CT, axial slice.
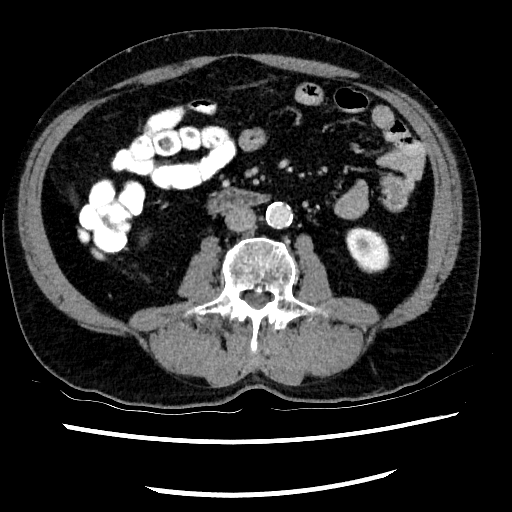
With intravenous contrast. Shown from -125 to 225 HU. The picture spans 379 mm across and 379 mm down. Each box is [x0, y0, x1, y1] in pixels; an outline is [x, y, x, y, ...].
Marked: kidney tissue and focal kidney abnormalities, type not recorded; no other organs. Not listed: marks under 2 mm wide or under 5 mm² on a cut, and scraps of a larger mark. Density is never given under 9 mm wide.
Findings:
This cut lies at the very end of the right kidney. Left kidney tissue: outline [353, 228, 366, 228, 367, 230, 372, 230, 377, 232, 377, 235, 380, 235, 385, 240, 386, 245, 388, 246, 389, 253, 389, 263, 385, 269, 381, 270, 380, 272, 366, 272, 351, 257, 349, 247, 347, 246, 347, 234], cut through its lower pole.